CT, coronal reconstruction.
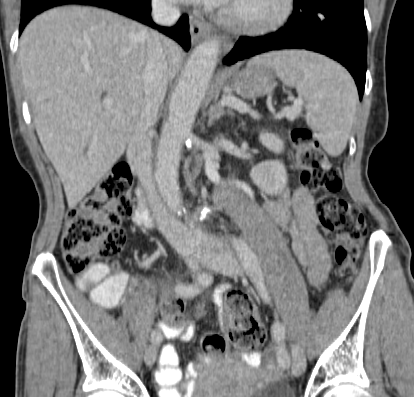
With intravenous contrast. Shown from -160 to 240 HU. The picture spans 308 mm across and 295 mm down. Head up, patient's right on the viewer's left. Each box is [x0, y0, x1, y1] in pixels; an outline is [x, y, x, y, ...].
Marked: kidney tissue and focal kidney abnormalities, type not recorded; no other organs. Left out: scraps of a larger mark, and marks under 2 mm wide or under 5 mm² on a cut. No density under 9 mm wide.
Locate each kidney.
No right kidney on this image. Left kidney tissue: in two parts, outline [270, 159, 281, 159, 284, 164, 284, 168, 288, 174, 288, 185, 279, 194, 266, 193, 259, 189, 254, 183, 254, 181, 250, 179, 251, 170, 257, 163, 260, 163, 262, 161, 268, 161] and outline [264, 129, 269, 133, 273, 133, 280, 138, 280, 140, 283, 144, 283, 151, 281, 151, 279, 153, 275, 151, 270, 151, 262, 145, 262, 142, 260, 137, 263, 134].
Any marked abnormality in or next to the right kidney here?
No.
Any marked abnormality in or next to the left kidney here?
No. The left kidney shows no marked focal abnormality here.